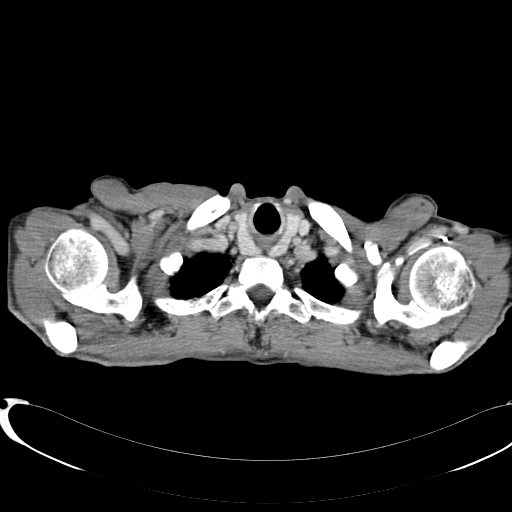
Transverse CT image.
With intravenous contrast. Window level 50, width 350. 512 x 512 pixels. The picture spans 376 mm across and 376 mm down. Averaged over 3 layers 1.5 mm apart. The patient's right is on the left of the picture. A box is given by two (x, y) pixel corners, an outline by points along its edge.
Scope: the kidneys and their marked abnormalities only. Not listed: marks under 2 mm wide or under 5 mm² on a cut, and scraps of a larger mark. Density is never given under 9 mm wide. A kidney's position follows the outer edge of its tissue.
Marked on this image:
This slice is roughly 26 cm above the level of the kidneys and shows no kidney.